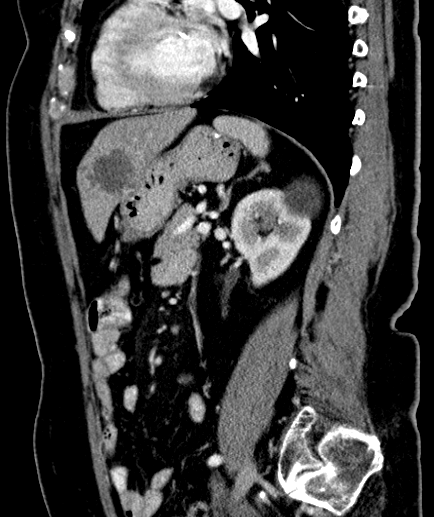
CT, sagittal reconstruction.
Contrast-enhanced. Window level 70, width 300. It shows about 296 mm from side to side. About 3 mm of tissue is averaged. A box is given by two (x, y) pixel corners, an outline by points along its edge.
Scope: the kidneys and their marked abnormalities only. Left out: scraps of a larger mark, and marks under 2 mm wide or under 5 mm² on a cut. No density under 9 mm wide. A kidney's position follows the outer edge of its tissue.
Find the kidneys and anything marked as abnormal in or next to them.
Left kidney tissue: outline (285, 189) (287, 190) (285, 203) (288, 212) (292, 217) (297, 219) (310, 217) (310, 231) (298, 254) (291, 264) (275, 279) (257, 286) (252, 282) (251, 268) (247, 259) (240, 254) (233, 240) (231, 231) (232, 219) (237, 206) (250, 195) (259, 191) (279, 191).
[{"finding": "lesion", "kidney": "left", "site": "posterior part", "size": "29 x 26 mm", "density": "average density 10 HU, darker than the nearby kidney tissue (about 125 HU)", "location": "(284, 176)-(324, 220)"}]